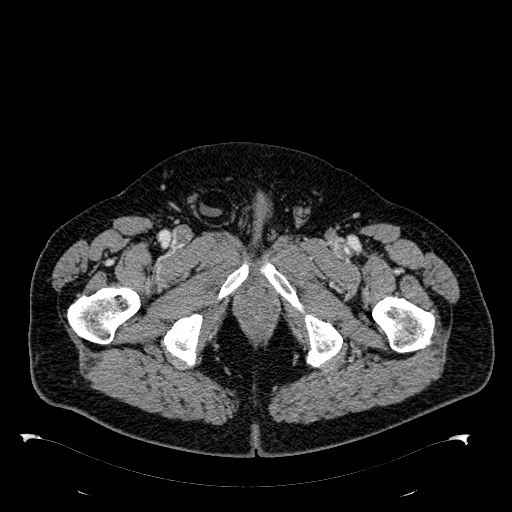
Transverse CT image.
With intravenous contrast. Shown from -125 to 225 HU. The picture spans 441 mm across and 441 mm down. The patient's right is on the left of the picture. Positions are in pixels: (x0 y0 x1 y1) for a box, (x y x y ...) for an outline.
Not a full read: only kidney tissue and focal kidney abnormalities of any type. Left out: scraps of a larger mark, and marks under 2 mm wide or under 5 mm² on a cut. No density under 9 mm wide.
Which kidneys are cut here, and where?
This slice is about 22 cm below the level of the kidneys and shows no kidney.
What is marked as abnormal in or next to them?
None.